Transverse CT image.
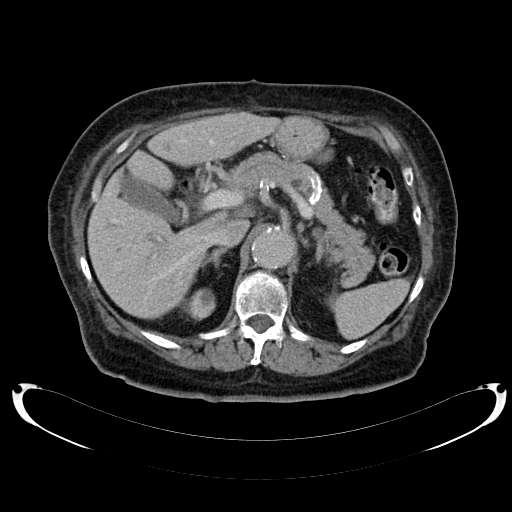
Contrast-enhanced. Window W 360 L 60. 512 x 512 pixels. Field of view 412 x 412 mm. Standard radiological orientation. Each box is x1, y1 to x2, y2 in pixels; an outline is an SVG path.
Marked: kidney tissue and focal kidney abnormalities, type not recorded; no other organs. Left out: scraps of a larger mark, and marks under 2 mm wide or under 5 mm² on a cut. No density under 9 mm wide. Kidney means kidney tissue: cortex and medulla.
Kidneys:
Right kidney tissue: outline M200 290H202L201 297L203 301L206 304H207L215 299V308L208 316L198 319L191 316L189 312V308L191 302L190 299L191 297L196 292Z; the slice crosses its upper pole. This cut lies at the very end of the left kidney.
Focal abnormality of the right kidney, lateral part, 11 x 8 mm, at x1=178 y1=298 x2=192 y2=313. The right kidney has a focal abnormality of 12 x 10 mm, anteromedial part, at x1=200 y1=288 x2=215 y2=305; average density 30 HU, hypodense to the adjacent parenchyma (90 HU).
Summary: two marked focal abnormalities.